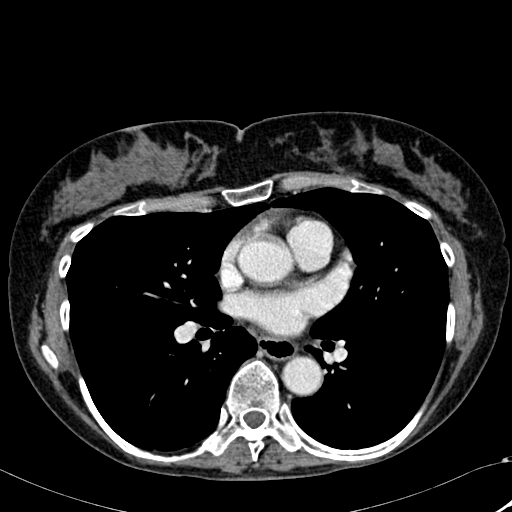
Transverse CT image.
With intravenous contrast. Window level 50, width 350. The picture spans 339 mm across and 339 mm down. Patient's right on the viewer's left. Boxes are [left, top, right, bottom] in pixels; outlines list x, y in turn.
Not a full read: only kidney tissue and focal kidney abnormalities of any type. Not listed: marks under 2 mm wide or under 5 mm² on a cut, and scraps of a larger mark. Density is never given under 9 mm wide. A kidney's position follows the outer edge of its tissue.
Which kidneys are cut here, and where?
This slice is roughly 12 cm above the level of the kidney and shows no kidney.
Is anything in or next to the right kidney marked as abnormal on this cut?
No.
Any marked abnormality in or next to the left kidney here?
No.